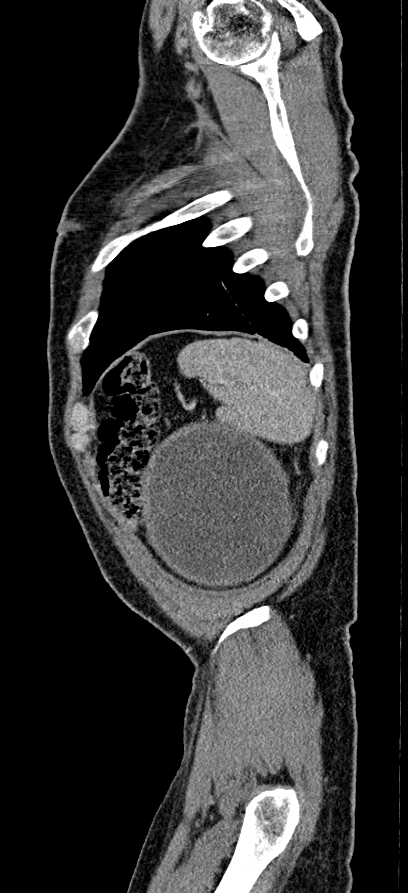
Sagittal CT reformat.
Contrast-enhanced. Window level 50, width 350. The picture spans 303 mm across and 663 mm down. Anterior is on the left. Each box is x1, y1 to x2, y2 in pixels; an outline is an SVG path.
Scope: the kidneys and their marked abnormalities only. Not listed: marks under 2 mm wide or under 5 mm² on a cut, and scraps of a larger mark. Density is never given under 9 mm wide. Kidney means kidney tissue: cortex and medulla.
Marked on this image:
No left kidney tissue is outlined on this cut, only the focal lesion.
Focal lesion of the left kidney, 124 mm, outline M200 424L223 426L252 439L271 457L284 476L286 485L285 504L290 519V535L288 541L282 553L266 571L243 584L207 585L200 583L198 581L190 580L188 577L177 574L171 568L165 565L154 543L146 534V527L148 523L147 507L145 504V498L141 490L144 483L146 473L160 448L174 432L187 425Z; mean about 10 HU.